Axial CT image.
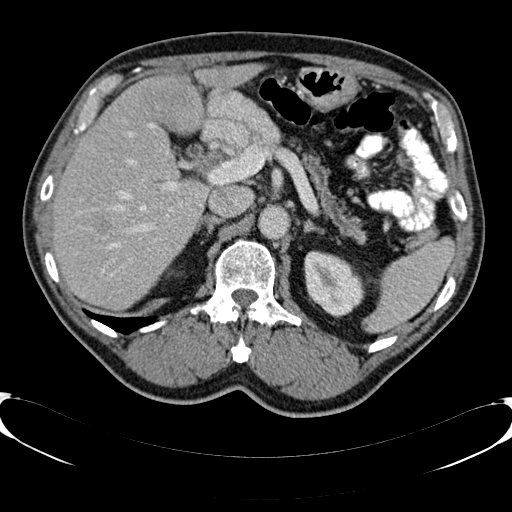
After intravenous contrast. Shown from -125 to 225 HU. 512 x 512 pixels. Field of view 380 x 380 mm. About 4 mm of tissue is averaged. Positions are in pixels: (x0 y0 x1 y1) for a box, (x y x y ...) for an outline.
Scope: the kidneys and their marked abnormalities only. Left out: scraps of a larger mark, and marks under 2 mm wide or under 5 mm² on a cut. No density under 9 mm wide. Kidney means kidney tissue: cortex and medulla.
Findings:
This cut lies at the very end of the right kidney. Left kidney tissue: outline (316 251 340 259 353 268 358 274 358 278 361 284 361 292 359 300 351 308 353 311 346 312 343 313 345 315 333 315 332 313 326 312 328 310 320 303 315 301 309 293 306 286 305 278 305 258 311 252), at the level of its upper pole.
No focal lesion is recorded in the left kidney on this cut.